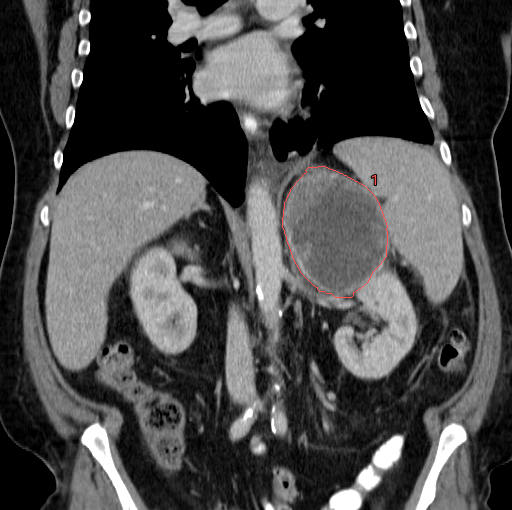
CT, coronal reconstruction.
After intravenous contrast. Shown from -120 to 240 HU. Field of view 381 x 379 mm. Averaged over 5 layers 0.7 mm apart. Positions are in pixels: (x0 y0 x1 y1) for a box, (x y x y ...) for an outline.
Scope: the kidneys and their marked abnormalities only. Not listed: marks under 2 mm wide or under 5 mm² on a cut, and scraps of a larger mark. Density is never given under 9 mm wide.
Right kidney (129 245 199 357). Left kidney tissue: outline (383 274 390 274 394 276 399 280 404 287 414 309 417 321 417 334 415 336 413 348 390 375 382 379 360 379 353 375 344 367 336 352 333 340 336 331 339 327 351 327 355 331 354 341 356 345 360 349 364 341 370 341 375 335 378 335 383 331 387 325 387 323 376 312 377 309 375 307 369 308 364 306 356 296 357 291 363 285 368 283 368 280 375 280 378 276).
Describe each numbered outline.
1. Mass next to the left kidney, 99 x 72 mm, more likely arising from the adrenal gland than from the kidney; mean about 30 HU, hypodense to the adjacent parenchyma (110 HU).